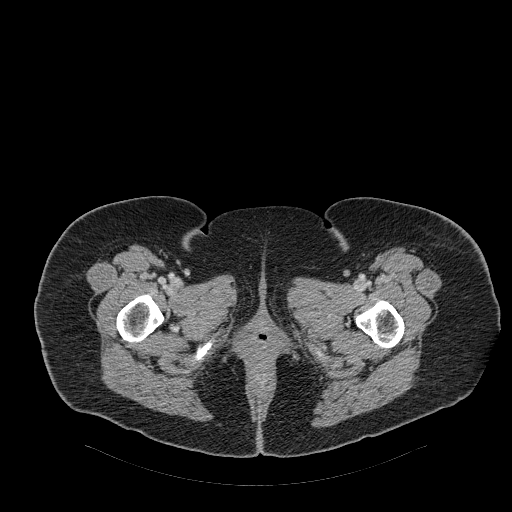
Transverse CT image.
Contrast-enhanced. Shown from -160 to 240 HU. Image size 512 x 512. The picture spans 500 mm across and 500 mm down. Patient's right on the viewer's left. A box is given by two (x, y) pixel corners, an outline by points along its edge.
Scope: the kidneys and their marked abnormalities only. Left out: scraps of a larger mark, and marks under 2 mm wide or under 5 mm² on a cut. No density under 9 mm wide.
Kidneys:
The slice lies below the level of the kidneys, by about 27 cm; no kidney tissue is cut.